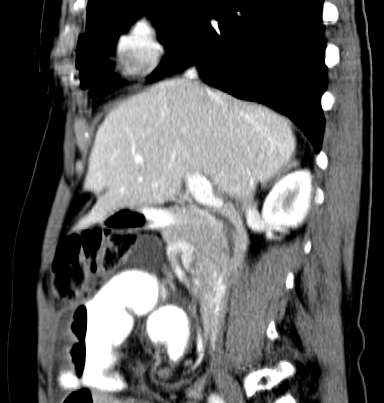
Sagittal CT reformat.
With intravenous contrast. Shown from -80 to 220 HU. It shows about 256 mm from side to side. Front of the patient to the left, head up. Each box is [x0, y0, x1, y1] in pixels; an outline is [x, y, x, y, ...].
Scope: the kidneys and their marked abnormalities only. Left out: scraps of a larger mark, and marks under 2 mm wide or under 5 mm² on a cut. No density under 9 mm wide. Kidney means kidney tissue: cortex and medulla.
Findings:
The right renal parenchyma is at [261, 167, 313, 228].
No focal abnormality is marked in the right kidney on this image.